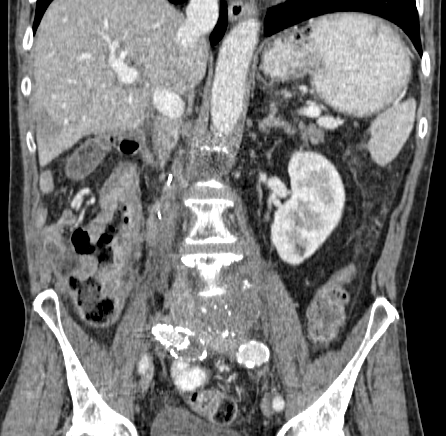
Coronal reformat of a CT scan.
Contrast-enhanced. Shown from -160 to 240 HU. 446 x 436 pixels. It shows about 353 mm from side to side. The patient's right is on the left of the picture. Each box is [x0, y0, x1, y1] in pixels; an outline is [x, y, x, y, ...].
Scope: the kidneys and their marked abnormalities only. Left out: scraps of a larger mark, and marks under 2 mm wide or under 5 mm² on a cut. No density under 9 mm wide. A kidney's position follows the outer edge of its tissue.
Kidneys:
The right kidney is not seen on this cut. The left renal parenchyma is at [269, 150, 347, 267].
11 by 7 mm lesion of the left kidney, lower pole, at [294, 242, 307, 257].